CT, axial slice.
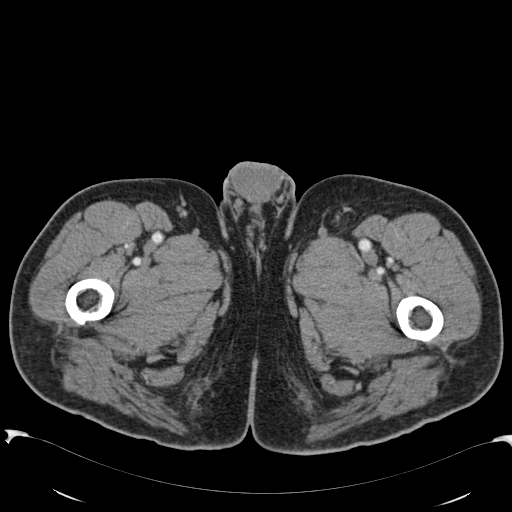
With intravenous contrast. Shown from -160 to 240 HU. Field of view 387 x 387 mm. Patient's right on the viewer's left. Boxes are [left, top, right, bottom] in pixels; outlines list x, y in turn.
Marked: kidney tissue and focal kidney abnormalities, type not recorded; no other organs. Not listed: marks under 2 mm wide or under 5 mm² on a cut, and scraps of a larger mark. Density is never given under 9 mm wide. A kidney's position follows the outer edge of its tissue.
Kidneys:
The slice lies below the level of the kidneys, by about 27 cm; no kidney tissue is cut.